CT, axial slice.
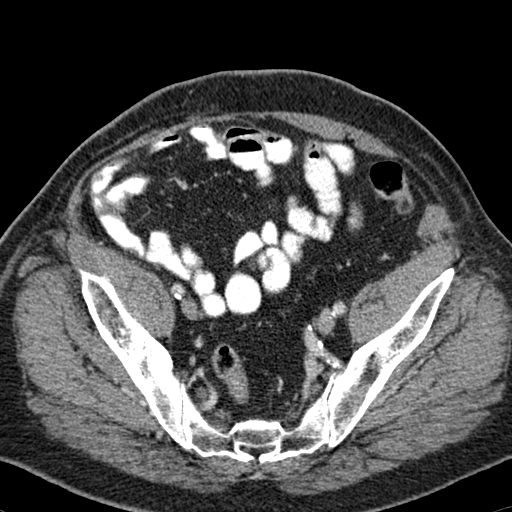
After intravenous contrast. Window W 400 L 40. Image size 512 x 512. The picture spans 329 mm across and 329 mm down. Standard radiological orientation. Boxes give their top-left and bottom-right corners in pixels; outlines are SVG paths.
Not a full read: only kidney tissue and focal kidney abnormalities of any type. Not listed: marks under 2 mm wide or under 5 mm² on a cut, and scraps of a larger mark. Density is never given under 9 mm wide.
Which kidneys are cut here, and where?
The slice lies below the level of the kidneys, by about 10 cm; no kidney tissue is cut.
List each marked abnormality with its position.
None.